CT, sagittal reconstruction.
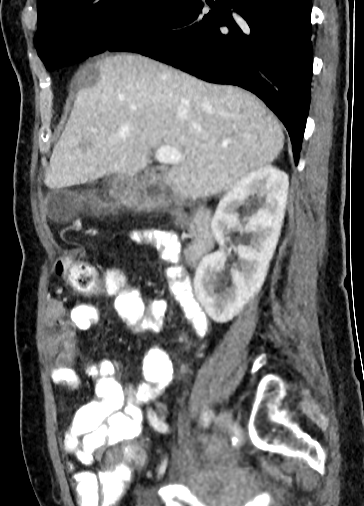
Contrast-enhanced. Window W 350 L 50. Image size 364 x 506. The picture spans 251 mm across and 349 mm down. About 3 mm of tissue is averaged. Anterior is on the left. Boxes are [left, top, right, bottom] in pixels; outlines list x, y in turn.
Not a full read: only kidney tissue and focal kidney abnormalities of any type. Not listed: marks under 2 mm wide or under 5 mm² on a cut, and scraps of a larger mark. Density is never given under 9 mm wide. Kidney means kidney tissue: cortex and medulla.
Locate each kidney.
Right kidney tissue: outline [269, 166, 273, 166, 279, 171, 283, 172, 288, 178, 287, 203, 285, 209, 285, 218, 282, 224, 281, 232, 262, 284, 249, 297, 241, 310, 231, 320, 224, 324, 220, 324, 211, 318, 197, 297, 194, 289, 195, 274, 203, 258, 206, 255, 214, 253, 220, 249, 219, 244, 216, 240, 213, 230, 212, 219, 224, 195, 241, 178, 252, 171].
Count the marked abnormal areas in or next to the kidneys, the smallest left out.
None.
No focal abnormality is marked in the right kidney on this image.